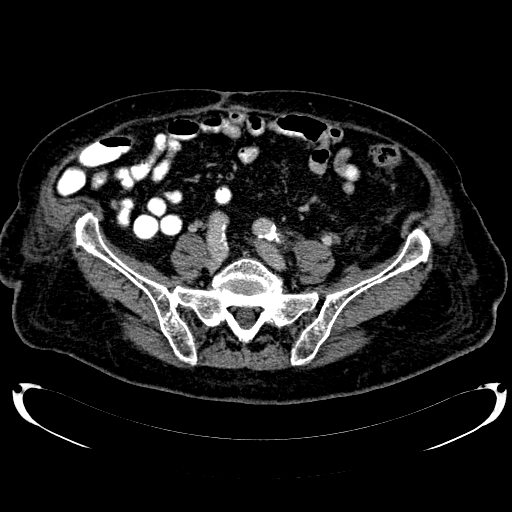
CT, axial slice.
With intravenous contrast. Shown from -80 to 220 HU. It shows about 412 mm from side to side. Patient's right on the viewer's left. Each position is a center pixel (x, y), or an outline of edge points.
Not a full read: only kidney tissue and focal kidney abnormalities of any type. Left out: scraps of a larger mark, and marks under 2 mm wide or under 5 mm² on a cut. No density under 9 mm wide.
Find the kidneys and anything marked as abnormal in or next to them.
This slice is roughly 5 cm below the level of the kidneys and shows no kidney.